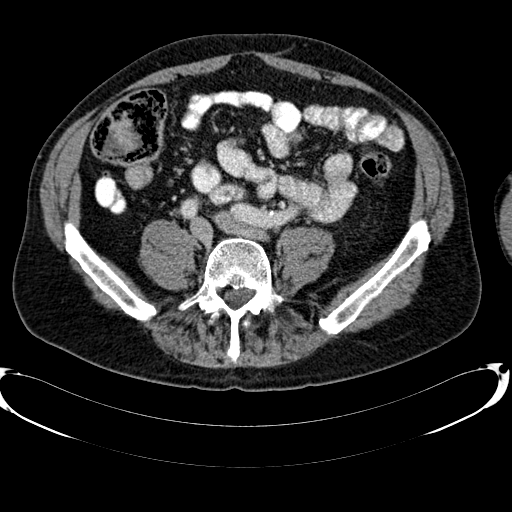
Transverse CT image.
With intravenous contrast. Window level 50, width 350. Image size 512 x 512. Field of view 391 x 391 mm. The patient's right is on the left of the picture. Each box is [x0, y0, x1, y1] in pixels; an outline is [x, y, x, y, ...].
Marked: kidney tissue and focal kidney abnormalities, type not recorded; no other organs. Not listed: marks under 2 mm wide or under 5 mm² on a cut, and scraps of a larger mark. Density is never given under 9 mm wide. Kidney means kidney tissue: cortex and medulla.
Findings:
No kidney is on this slice, which lies less than 3 cm below the level of the kidneys.